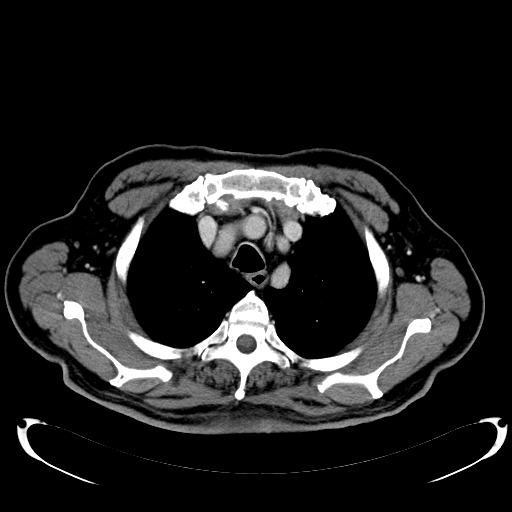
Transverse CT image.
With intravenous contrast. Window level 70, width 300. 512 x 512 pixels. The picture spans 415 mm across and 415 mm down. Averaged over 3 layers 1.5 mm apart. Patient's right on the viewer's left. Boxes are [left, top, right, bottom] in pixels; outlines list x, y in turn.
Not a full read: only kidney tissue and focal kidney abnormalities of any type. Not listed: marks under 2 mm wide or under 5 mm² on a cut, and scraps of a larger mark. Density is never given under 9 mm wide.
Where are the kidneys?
No kidney is on this slice, which lies about 27 cm above the level of the kidneys.
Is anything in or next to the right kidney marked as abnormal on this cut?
No.
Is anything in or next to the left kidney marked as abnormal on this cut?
No.